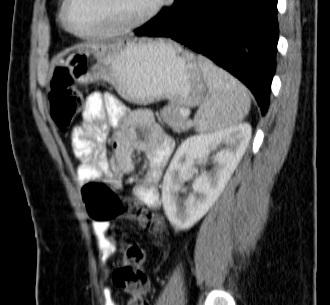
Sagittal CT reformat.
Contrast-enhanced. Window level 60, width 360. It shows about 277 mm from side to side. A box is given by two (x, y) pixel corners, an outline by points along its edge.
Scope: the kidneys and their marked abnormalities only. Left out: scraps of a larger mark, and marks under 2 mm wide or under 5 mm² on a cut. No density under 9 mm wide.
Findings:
Left kidney tissue: (159, 121)-(254, 233).
The left kidney shows no marked focal abnormality here.